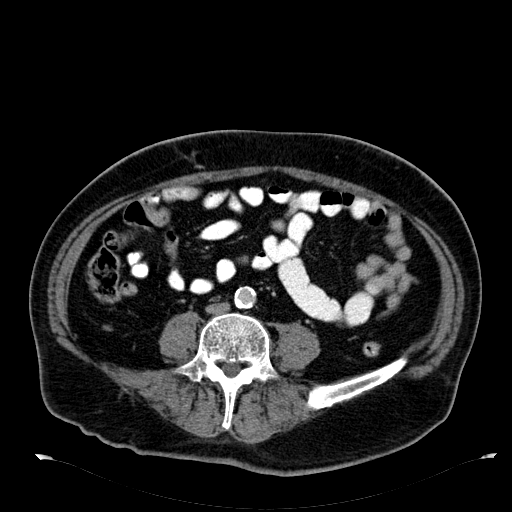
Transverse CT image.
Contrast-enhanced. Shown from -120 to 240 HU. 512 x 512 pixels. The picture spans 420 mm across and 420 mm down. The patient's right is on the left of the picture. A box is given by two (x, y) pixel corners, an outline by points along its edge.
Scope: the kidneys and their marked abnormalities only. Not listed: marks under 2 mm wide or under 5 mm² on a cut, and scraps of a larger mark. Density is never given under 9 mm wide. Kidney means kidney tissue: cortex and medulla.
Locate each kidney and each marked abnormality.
The slice lies below the level of the kidneys, by roughly 4 cm; no kidney tissue is cut.